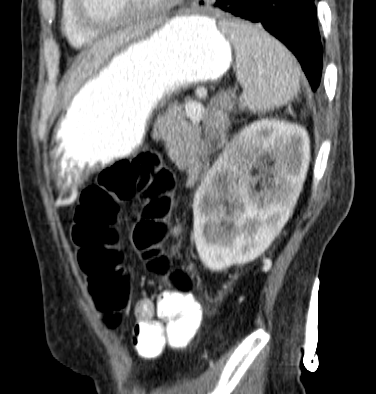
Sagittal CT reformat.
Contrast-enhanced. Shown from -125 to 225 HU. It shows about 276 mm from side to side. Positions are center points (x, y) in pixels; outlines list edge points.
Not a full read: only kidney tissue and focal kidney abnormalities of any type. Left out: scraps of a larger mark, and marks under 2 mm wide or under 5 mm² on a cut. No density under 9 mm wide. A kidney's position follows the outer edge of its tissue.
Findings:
Left kidney tissue: outline (261, 120) (277, 120) (295, 123) (304, 128) (311, 142) (306, 177) (303, 179) (301, 189) (297, 195) (294, 207) (290, 212) (290, 216) (270, 245) (264, 249) (262, 253) (246, 263) (232, 264) (222, 270) (214, 270) (202, 263) (195, 244) (193, 208) (195, 197) (198, 192) (198, 189) (206, 179) (208, 172) (212, 169) (231, 144) (232, 139) (249, 125).
No abnormality is recorded in the left kidney on this cut.